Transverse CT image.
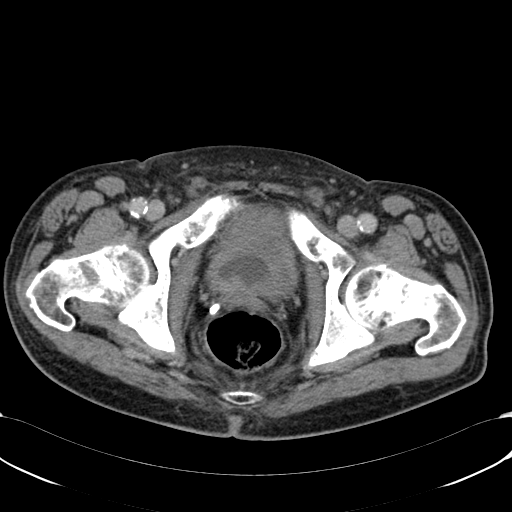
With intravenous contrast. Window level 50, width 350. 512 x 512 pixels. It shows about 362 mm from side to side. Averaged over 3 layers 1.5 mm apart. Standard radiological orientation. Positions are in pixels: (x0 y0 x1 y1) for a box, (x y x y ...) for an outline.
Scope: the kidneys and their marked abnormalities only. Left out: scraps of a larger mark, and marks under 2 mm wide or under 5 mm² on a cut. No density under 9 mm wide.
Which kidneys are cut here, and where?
This slice is about 17 cm below the level of the kidneys and shows no kidney.
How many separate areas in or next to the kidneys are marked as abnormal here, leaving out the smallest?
None.